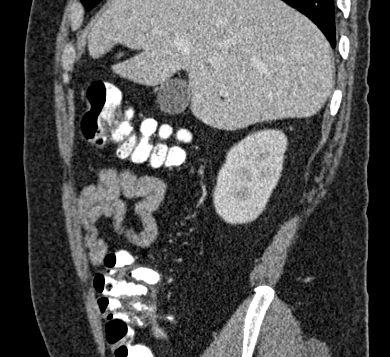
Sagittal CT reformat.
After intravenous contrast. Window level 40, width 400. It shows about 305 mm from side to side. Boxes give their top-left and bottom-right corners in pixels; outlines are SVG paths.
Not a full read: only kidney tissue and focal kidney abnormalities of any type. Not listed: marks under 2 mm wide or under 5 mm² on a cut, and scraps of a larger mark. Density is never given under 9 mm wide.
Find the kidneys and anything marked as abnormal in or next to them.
Right kidney tissue: x1=212 y1=128 x2=289 y2=225.
The right kidney shows no marked focal abnormality here.